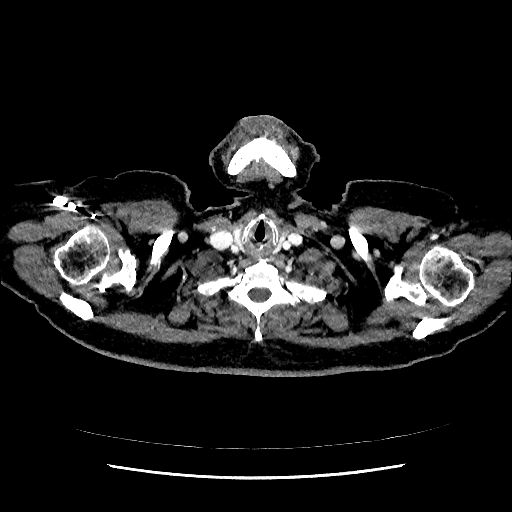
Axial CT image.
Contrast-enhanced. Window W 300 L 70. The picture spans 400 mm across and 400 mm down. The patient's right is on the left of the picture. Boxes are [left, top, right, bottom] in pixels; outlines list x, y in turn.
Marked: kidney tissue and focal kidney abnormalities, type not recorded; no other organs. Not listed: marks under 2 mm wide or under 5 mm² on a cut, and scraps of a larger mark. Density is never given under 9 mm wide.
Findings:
No kidney is on this slice, which lies about 22 cm above the level of the kidneys.